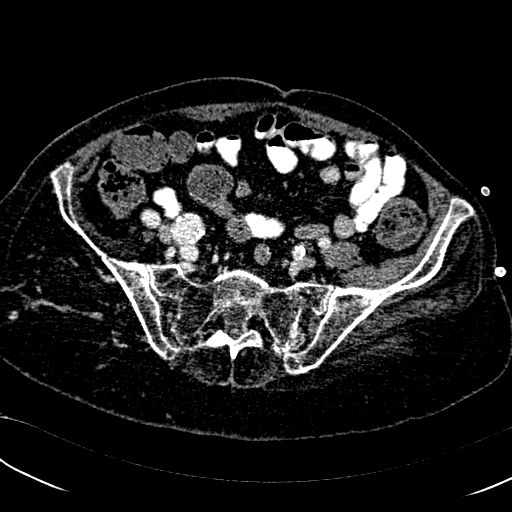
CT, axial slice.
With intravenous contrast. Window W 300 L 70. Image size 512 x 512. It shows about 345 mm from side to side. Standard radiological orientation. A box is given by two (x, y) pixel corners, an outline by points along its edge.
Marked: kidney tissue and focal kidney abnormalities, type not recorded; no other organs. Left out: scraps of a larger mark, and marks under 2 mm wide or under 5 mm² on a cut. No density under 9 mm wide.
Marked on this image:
This slice is roughly 9 cm below the level of the kidney and shows no kidney.